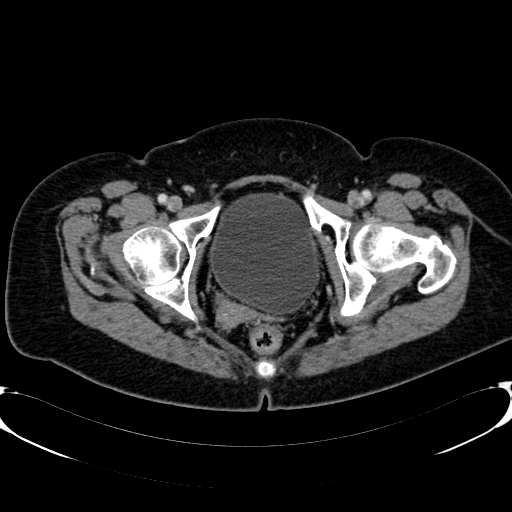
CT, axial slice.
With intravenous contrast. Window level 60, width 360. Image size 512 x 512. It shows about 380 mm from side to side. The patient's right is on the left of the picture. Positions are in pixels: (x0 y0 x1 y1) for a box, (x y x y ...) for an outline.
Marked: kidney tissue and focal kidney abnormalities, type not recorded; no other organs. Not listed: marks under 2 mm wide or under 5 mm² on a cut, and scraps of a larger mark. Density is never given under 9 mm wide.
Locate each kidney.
The slice lies below the level of the kidney, by about 16 cm; no kidney tissue is cut.
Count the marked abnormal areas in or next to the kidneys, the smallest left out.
None.